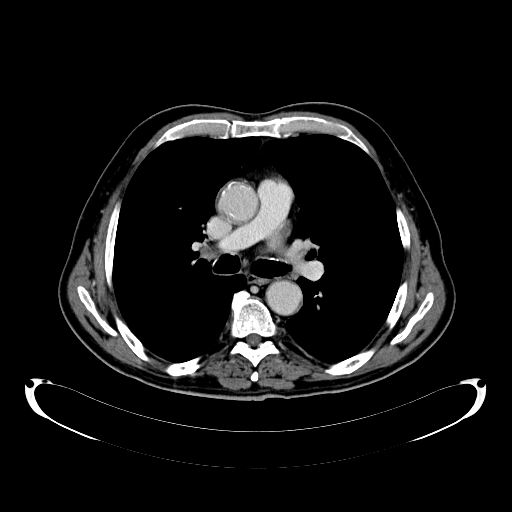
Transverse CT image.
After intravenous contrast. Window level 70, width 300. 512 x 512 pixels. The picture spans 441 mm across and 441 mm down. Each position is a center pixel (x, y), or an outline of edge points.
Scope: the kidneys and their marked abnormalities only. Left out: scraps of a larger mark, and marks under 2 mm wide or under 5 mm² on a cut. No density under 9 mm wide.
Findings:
The slice lies above the level of the kidneys, by roughly 15 cm; no kidney tissue is cut.